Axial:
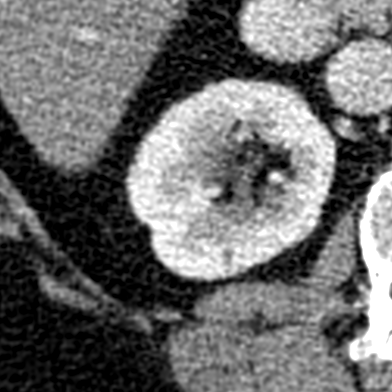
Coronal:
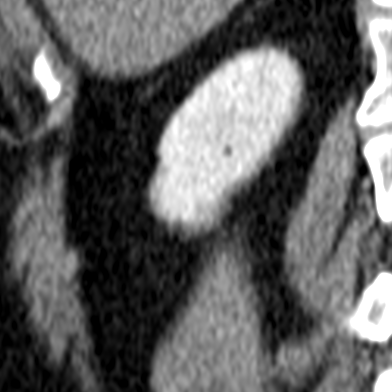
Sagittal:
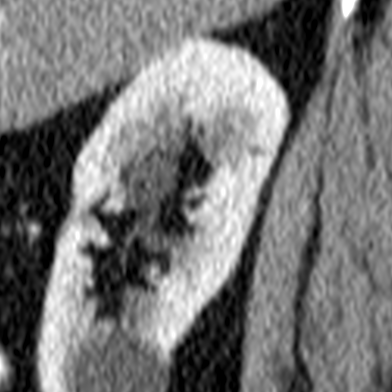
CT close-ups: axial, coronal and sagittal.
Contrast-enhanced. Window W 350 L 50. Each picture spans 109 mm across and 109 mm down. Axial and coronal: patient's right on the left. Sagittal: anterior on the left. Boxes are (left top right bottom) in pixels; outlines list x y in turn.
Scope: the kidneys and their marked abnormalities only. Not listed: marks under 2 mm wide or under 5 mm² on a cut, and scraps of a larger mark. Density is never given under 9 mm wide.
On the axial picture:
Right kidney tissue: (125 78 339 283).
6 x 4 mm abnormality of the right kidney, posterior part, at (220 246 237 271).
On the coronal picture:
The right renal parenchyma is at (152 48 299 229).
Abnormality of the right kidney, at (221 144 236 158); under 5 mm on this cut.
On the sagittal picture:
Right kidney tissue: outline (185 42 218 44 251 54 265 72 274 78 288 98 288 125 280 138 278 152 264 180 263 190 258 197 256 213 246 244 240 251 235 267 223 288 216 293 197 317 172 355 164 356 149 339 143 337 130 326 129 314 138 297 153 287 157 276 172 262 174 248 188 231 189 217 197 211 203 201 210 175 210 164 198 132 187 125 165 149 141 157 125 166 100 198 89 207 82 245 90 302 94 309 110 324 112 331 93 339 84 339 80 343 79 353 70 358 64 374 69 391 43 391 39 365 42 319 45 312 45 301 51 288 60 239 74 202 73 169 86 143 94 131 101 126 114 100 126 90 142 68 151 64 159 55) (cut off by the picture's edge).
Right renal abnormality, at (62 326 169 391); partly outside the picture. 6 x 4 mm abnormality of the right kidney, posterior upper third, at (246 143 270 159).
The abnormality at (220 246 237 271) (axial), (221 144 236 158) (coronal) and (246 143 270 159) (sagittal) is one and the same: right kidney, posterior upper third, 4 mm wide, 6 mm deep and 3 mm tall on these cuts.